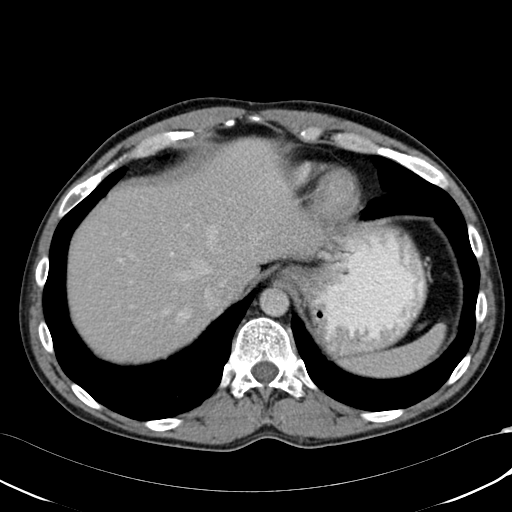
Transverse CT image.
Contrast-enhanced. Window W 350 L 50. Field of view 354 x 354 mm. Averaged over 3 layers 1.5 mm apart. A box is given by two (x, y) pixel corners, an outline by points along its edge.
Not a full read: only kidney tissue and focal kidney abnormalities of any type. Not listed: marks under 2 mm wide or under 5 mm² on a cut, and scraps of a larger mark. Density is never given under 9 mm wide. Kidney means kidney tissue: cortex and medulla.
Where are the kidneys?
The slice lies above the level of the kidneys, by roughly 4 cm; no kidney tissue is cut.
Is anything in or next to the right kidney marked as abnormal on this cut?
No.
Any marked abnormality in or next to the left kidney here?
No.